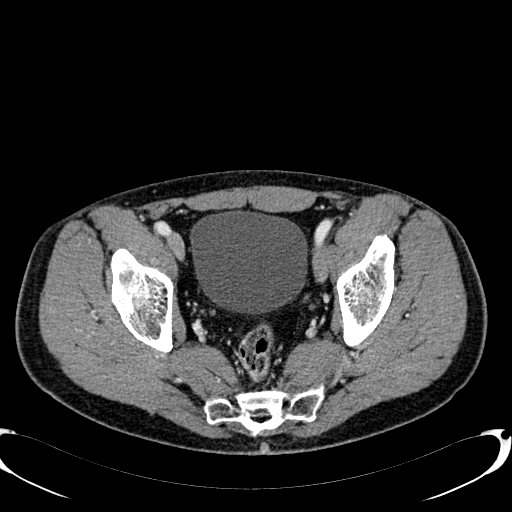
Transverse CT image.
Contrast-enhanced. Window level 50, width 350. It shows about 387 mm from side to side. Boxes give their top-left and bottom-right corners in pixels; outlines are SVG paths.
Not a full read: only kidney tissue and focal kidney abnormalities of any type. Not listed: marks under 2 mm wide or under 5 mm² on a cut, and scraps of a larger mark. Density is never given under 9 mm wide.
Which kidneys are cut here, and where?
No kidney is on this slice, which lies about 18 cm below the level of the kidney.
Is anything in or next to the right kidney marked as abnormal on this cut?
No.
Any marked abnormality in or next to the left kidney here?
No.